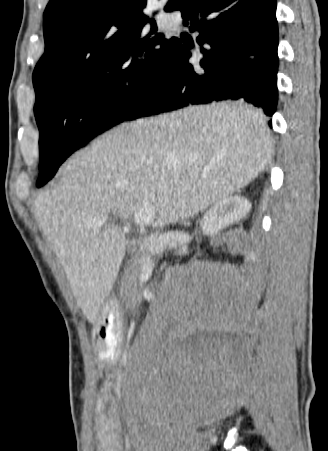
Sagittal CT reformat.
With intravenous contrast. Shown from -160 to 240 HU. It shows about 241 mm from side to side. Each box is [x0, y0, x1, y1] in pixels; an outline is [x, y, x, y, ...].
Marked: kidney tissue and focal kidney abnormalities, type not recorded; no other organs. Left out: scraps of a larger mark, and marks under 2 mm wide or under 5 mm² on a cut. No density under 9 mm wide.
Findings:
Right kidney [198, 194, 253, 242].
No abnormality is recorded in the right kidney on this cut.